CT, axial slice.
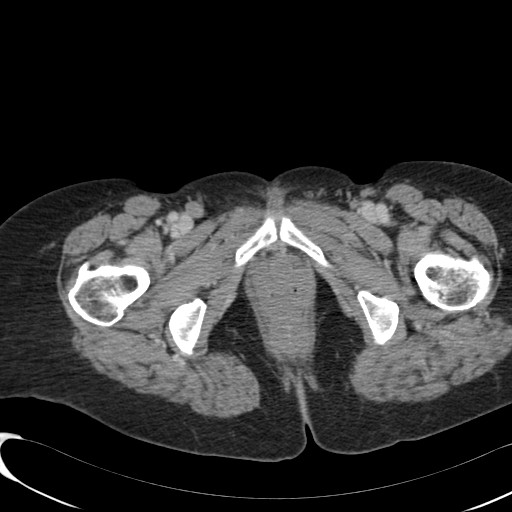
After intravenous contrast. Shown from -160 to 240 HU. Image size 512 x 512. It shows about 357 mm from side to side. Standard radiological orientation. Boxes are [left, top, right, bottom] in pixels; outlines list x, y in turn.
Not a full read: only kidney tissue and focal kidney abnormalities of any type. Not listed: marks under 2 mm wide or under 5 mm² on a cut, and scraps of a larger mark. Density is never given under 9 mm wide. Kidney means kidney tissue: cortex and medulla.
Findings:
This slice is roughly 20 cm below the level of the kidneys and shows no kidney.